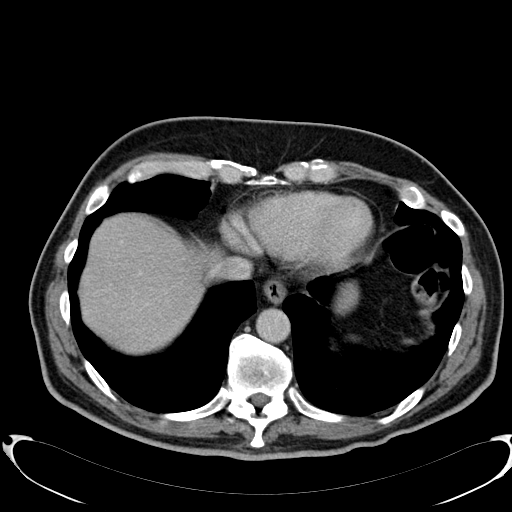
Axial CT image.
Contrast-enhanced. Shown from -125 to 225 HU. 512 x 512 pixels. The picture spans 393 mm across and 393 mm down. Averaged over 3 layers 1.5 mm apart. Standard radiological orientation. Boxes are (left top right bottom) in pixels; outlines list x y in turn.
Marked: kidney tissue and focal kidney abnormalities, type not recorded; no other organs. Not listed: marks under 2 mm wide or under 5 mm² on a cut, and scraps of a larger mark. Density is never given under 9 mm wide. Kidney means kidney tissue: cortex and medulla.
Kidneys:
This slice is about 7 cm above the level of the kidneys and shows no kidney.